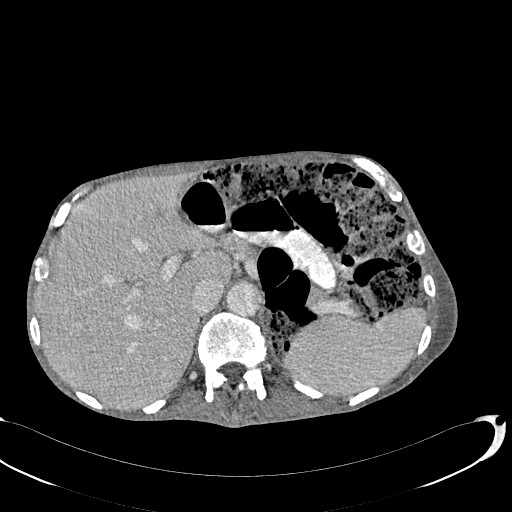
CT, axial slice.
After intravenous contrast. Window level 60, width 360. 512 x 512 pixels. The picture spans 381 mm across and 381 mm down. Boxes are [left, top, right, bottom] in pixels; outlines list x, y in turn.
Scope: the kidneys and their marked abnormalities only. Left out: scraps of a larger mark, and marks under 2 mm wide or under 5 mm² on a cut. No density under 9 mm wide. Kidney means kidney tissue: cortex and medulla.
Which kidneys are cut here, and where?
This slice is roughly 4 cm above the level of the kidney and shows no kidney.
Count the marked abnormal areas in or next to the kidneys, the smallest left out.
None.